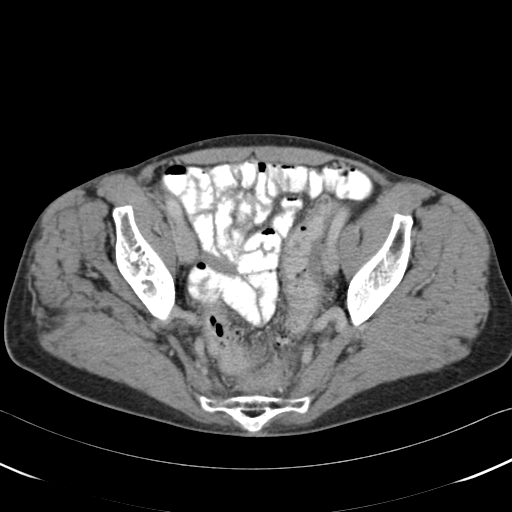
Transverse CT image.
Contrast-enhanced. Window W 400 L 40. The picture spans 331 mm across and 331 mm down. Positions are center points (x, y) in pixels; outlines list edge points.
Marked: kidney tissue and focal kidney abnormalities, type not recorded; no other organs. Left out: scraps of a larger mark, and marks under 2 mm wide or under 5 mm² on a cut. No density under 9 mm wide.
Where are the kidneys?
This slice is roughly 6 cm below the level of the kidneys and shows no kidney.
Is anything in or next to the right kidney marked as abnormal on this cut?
No.
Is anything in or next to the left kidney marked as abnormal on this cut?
No.